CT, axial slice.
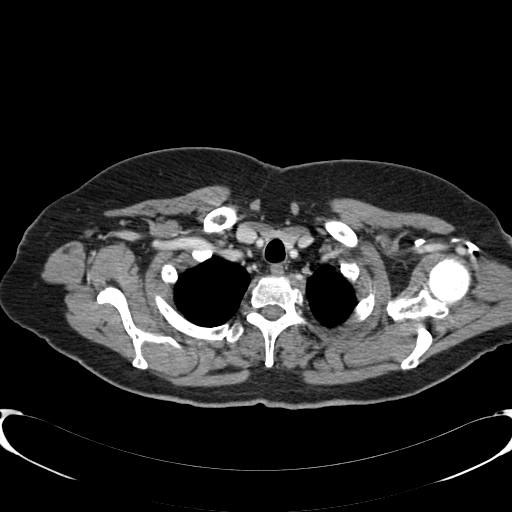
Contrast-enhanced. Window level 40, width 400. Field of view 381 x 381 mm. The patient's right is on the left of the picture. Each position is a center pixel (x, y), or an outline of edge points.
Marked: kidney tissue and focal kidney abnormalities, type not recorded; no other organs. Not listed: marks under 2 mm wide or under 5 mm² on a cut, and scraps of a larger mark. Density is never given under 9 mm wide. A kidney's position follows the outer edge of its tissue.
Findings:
This slice is roughly 27 cm above the level of the kidneys and shows no kidney.